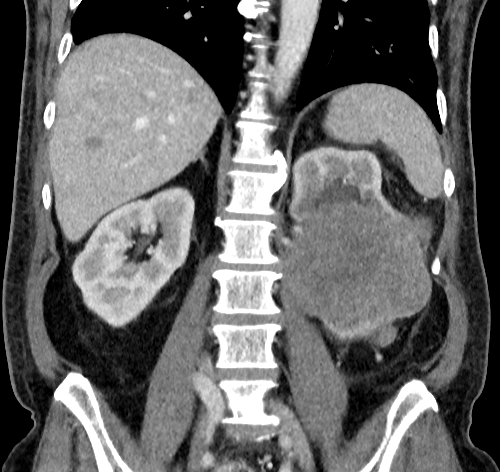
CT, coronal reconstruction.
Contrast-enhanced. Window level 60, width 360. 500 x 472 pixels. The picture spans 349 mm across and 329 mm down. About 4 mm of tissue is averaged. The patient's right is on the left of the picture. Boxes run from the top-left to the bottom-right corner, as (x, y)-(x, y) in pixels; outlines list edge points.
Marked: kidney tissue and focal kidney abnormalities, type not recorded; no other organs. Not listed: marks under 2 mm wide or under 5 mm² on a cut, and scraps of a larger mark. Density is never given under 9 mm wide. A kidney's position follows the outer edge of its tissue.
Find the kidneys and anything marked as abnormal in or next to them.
Right kidney tissue: (71, 187)-(197, 329). Left kidney tissue: outline (320, 146) (336, 146) (344, 150) (368, 150) (374, 152) (381, 166) (381, 190) (392, 207) (387, 208) (375, 204) (356, 203) (327, 204) (310, 212) (316, 214) (316, 217) (305, 218) (292, 223) (290, 213) (294, 188) (295, 163) (300, 156).
| Finding and side | Description | Size on this cut | Attenuation | Position |
|---|---|---|---|---|
| abnormality, left kidney | - | 11.4 x 10.8 cm | about 60 HU inside, higher than the kidney tissue beside it (about 35 HU) | outline (334, 203) (377, 204) (391, 208) (399, 213) (421, 216) (430, 227) (431, 233) (424, 244) (429, 261) (428, 300) (424, 307) (415, 314) (403, 318) (402, 320) (396, 321) (393, 324) (391, 326) (393, 328) (396, 328) (396, 335) (393, 341) (386, 347) (376, 344) (377, 337) (379, 335) (377, 334) (373, 334) (368, 337) (362, 337) (360, 340) (347, 340) (339, 338) (332, 334) (314, 316) (296, 308) (281, 295) (282, 266) (283, 262) (286, 259) (286, 245) (292, 236) (294, 223) (303, 218) (316, 217) (318, 216) (311, 213) (310, 210) (317, 209) (324, 204) |